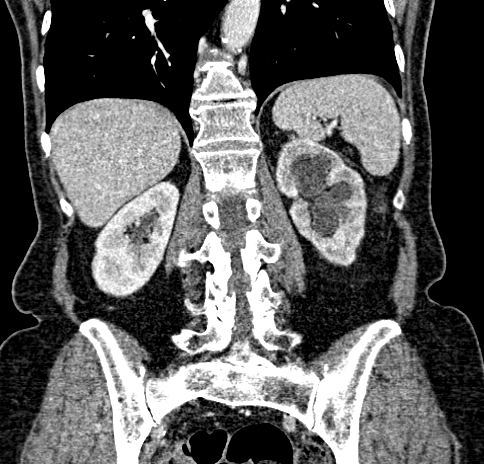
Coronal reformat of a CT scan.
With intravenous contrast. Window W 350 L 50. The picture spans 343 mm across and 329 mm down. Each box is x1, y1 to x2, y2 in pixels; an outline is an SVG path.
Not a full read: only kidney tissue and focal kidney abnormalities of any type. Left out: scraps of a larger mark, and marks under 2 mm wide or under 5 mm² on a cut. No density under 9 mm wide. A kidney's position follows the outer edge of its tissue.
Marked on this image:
The right renal parenchyma is at x1=91 y1=179 x2=180 y2=298. Left kidney tissue: x1=274 y1=136 x2=369 y2=269.
No focal abnormality is recorded in the left kidney on this cut.